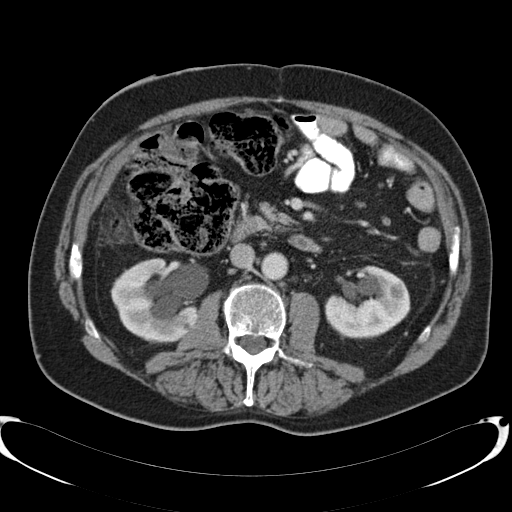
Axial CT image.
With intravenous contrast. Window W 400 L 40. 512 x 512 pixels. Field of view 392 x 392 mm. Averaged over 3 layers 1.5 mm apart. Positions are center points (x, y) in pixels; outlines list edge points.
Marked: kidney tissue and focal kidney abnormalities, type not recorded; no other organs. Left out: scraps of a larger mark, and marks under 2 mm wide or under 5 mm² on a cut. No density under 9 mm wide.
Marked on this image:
Right kidney tissue: outline (154, 259) (165, 261) (165, 269) (161, 273) (155, 273) (145, 283) (144, 289) (146, 297) (150, 302) (150, 311) (155, 316) (163, 317) (164, 319) (171, 319) (172, 317) (178, 315) (185, 308) (189, 307) (195, 307) (197, 312) (199, 313) (199, 319) (193, 327) (189, 323) (186, 323) (184, 325) (184, 328) (188, 331) (178, 341) (148, 341) (145, 340) (143, 337) (137, 336) (136, 334) (132, 333) (125, 327) (123, 322) (121, 321) (118, 308) (115, 306) (114, 300) (112, 299) (112, 289) (114, 288) (115, 282) (118, 280) (121, 274) (137, 264), cut through its mid portion. Left kidney tissue: outline (366, 266) (376, 266) (377, 268) (387, 270) (388, 272) (400, 278) (405, 283) (410, 296) (409, 313) (404, 320) (395, 325) (388, 332) (380, 334) (379, 336) (362, 338) (342, 336) (330, 325) (327, 319) (327, 314) (325, 313) (325, 306) (327, 305) (328, 299) (332, 296) (338, 296) (339, 298) (345, 299) (348, 303) (353, 304) (356, 307) (361, 306) (367, 300) (378, 299) (381, 294) (380, 288) (374, 280) (372, 280) (367, 274) (362, 272) (362, 269), at the level of its mid portion.
6 mm lesion of the right kidney, posteromedial part, at center (187, 326). 13 mm lesion of the left kidney, anterolateral part, at center (396, 291); mean about 55 HU, hypodense to the adjacent parenchyma (110 HU).
Summary: two marked lesions; the largest, on the left, measures 13 mm.